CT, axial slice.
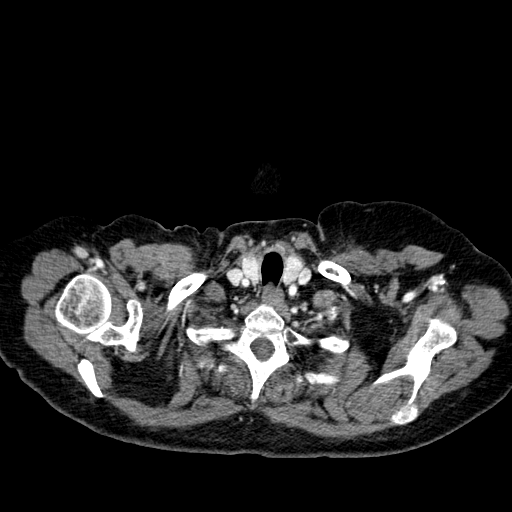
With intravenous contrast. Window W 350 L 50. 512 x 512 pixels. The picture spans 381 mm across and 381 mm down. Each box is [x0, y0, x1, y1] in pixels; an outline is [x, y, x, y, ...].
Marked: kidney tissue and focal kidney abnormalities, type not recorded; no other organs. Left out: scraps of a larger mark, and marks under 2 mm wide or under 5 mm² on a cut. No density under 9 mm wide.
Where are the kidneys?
The slice lies above the level of the kidneys, by about 20 cm; no kidney tissue is cut.
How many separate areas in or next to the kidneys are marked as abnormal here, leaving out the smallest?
None.